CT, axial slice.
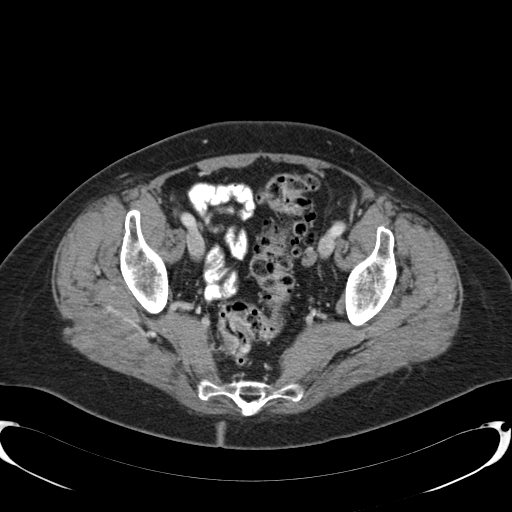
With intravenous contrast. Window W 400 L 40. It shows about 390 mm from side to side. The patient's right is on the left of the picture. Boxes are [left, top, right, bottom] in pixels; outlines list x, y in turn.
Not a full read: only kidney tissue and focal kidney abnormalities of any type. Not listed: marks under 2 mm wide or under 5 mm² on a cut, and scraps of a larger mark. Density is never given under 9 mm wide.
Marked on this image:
The slice lies below the level of the kidney, by roughly 12 cm; no kidney tissue is cut.